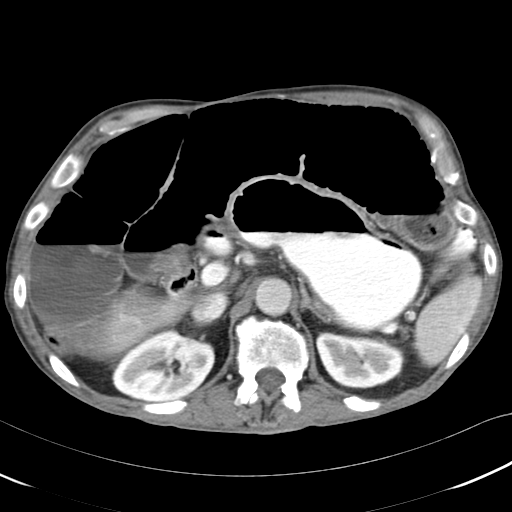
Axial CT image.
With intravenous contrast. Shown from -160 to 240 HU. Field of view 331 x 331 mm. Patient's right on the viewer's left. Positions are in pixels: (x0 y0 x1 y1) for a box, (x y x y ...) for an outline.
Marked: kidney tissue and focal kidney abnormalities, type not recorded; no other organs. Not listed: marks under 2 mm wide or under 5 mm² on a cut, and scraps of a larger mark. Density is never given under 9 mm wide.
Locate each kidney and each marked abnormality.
Right kidney tissue: (112 330 216 403). Left kidney tissue: (315 333 402 389), cut through its upper third.
No focal abnormality is marked in either kidney on this image.